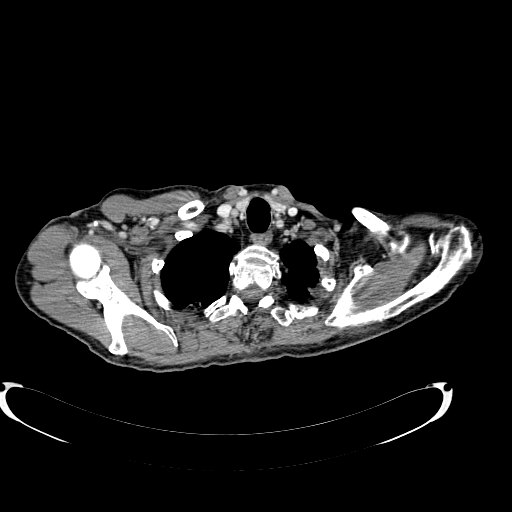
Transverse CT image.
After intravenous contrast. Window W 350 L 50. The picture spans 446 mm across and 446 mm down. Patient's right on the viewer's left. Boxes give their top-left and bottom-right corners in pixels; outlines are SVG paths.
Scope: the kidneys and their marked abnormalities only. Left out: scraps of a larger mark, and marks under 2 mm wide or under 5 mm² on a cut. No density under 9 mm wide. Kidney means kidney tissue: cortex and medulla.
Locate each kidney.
This slice is about 28 cm above the level of the kidneys and shows no kidney.
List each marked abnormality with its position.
None.